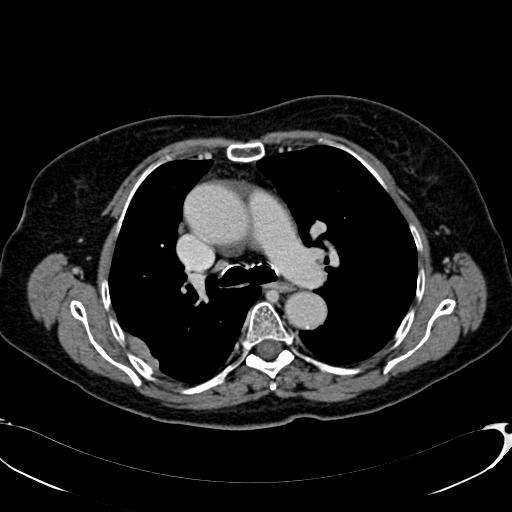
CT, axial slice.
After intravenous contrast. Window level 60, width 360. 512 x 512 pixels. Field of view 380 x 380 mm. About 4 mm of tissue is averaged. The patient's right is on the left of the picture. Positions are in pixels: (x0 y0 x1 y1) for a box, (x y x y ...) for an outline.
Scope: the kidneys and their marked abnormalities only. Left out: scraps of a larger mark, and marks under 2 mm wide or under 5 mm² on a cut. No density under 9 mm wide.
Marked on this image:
This slice is about 17 cm above the level of the kidneys and shows no kidney.